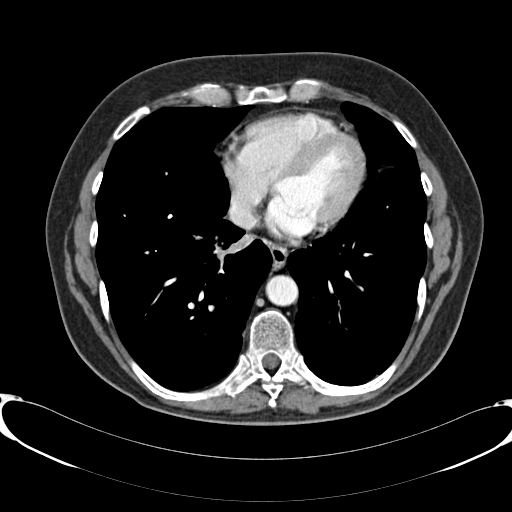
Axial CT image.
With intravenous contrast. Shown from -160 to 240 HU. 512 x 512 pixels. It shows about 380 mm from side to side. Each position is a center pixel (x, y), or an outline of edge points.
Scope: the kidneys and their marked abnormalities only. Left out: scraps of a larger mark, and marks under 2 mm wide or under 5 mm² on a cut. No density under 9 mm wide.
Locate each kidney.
This slice is about 11 cm above the level of the kidneys and shows no kidney.
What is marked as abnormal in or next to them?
None.